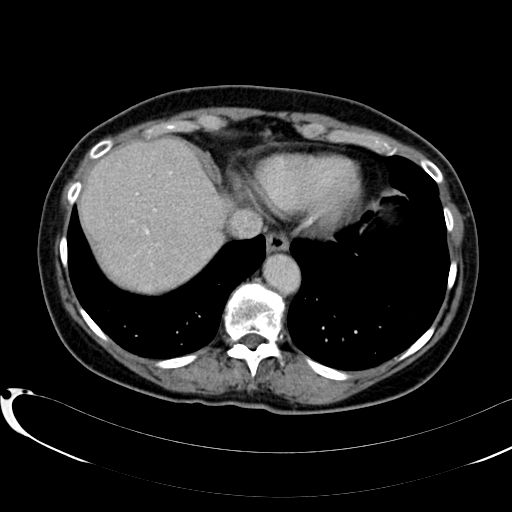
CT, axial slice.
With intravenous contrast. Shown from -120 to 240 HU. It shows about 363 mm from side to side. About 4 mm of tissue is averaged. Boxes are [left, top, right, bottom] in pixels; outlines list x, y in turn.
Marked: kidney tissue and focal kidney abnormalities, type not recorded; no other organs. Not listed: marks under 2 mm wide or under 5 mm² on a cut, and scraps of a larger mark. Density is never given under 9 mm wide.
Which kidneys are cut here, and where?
This slice is roughly 5 cm above the level of the kidneys and shows no kidney.
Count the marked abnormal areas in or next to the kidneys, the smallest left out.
None.